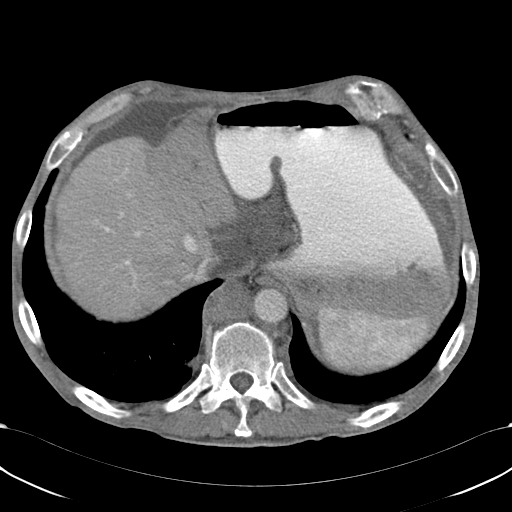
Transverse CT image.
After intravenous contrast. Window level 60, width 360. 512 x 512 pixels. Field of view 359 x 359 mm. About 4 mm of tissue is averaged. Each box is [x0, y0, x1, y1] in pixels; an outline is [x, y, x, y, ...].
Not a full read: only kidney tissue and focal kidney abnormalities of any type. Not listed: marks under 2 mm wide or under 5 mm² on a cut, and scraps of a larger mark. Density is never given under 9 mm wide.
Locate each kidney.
This slice is roughly 6 cm above the level of the kidney and shows no kidney.
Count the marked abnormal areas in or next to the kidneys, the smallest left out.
None.